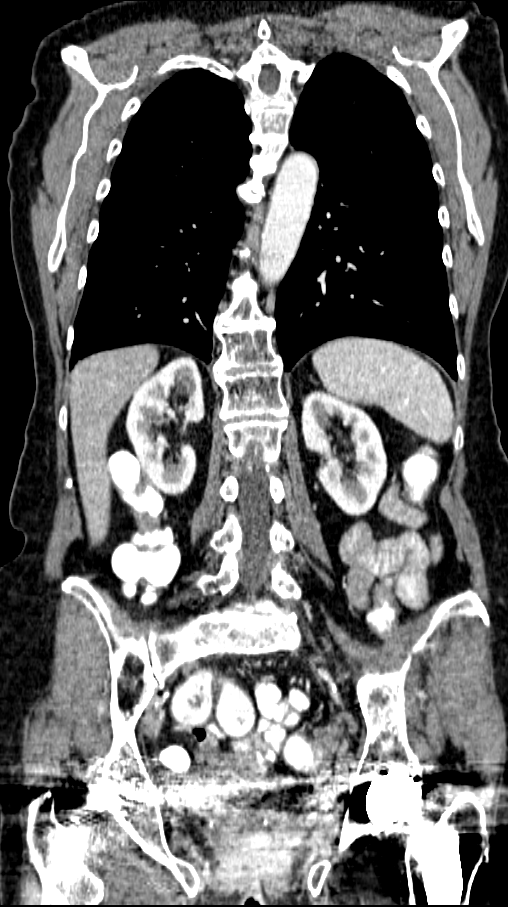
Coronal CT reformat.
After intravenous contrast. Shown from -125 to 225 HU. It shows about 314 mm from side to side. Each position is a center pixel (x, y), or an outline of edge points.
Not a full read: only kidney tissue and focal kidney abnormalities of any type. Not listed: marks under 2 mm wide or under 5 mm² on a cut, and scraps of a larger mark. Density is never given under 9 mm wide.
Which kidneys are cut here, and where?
Right kidney tissue: outline (180, 357) (191, 357) (195, 362) (200, 377) (200, 385) (203, 389) (204, 415) (202, 420) (196, 423) (191, 423) (187, 420) (186, 411) (189, 404) (190, 397) (180, 387) (176, 386) (171, 390) (166, 400) (167, 406) (165, 413) (153, 422) (152, 434) (154, 441) (166, 443) (165, 449) (163, 451) (163, 460) (167, 466) (171, 464) (174, 466) (177, 463) (183, 447) (188, 445) (194, 450) (195, 467) (190, 483) (185, 491) (178, 496) (172, 496) (156, 488) (148, 478) (147, 473) (144, 471) (142, 464) (139, 461) (139, 456) (136, 453) (134, 446) (130, 442) (127, 434) (127, 416) (129, 414) (130, 404) (134, 399) (134, 394) (137, 389) (142, 385) (143, 382) (147, 381) (150, 377) (153, 377) (164, 369) (170, 362) (177, 360). Left kidney tissue: outline (315, 391) (324, 391) (327, 394) (335, 396) (343, 401) (347, 401) (353, 406) (356, 406) (361, 411) (364, 411) (365, 414) (369, 416) (378, 430) (387, 458) (387, 474) (385, 477) (385, 481) (382, 485) (382, 488) (379, 491) (378, 496) (375, 500) (374, 505) (364, 515) (348, 515) (345, 511) (341, 510) (336, 502) (333, 500) (333, 498) (328, 493) (320, 480) (320, 470) (325, 459) (321, 455) (309, 449) (309, 446) (304, 440) (304, 434) (302, 432) (302, 409) (304, 407) (305, 399).
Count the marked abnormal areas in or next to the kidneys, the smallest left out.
None.
No lesion is recorded in either kidney on this cut.